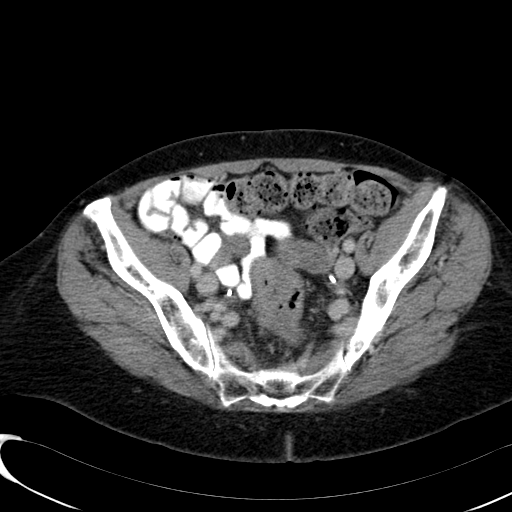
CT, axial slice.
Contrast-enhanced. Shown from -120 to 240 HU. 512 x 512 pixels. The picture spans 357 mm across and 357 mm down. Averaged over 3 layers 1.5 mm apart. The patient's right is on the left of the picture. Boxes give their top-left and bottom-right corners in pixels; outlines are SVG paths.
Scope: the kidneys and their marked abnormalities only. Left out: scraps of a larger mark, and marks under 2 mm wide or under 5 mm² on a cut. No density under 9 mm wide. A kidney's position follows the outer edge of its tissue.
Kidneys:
No kidney is on this slice, which lies about 11 cm below the level of the kidneys.